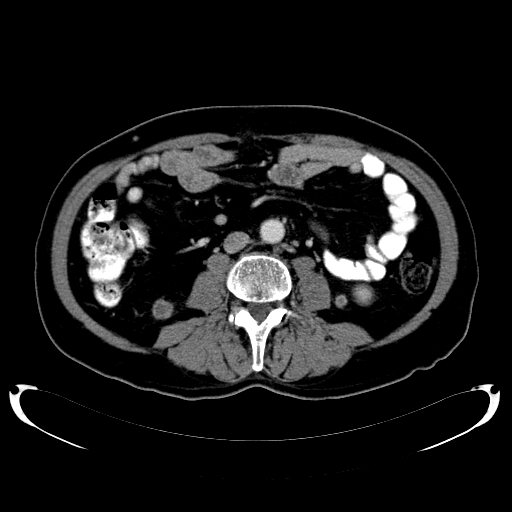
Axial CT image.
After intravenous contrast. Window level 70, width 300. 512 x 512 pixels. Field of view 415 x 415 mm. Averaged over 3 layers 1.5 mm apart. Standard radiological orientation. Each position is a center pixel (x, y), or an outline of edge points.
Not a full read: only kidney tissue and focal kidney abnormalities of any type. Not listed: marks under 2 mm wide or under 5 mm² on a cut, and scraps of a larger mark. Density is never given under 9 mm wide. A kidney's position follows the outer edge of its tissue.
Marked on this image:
No right kidney on this image. Left kidney tissue: outline (358, 285) (369, 286) (373, 290) (374, 299) (369, 305) (361, 305) (360, 303) (355, 300) (354, 289) (355, 286); the slice crosses its lower third.
No abnormality is recorded in the left kidney on this cut.